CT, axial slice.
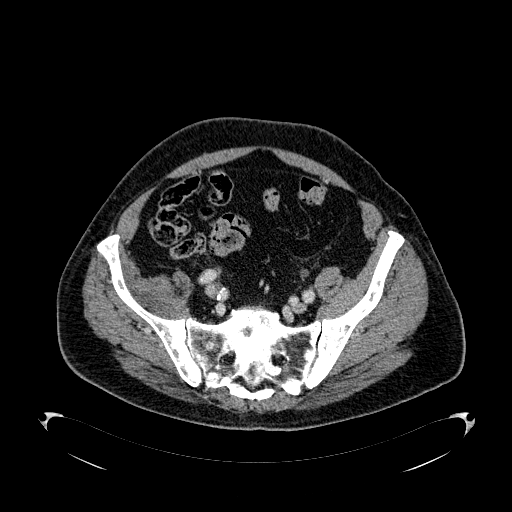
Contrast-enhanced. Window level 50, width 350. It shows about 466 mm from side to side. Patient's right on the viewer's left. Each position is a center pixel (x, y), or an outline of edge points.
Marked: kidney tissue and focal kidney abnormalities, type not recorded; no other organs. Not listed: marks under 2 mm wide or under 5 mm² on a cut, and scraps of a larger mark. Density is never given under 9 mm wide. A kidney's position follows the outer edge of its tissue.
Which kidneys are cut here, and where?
This slice is roughly 12 cm below the level of the kidneys and shows no kidney.
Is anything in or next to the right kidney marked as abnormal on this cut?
No.
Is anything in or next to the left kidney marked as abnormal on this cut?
No.